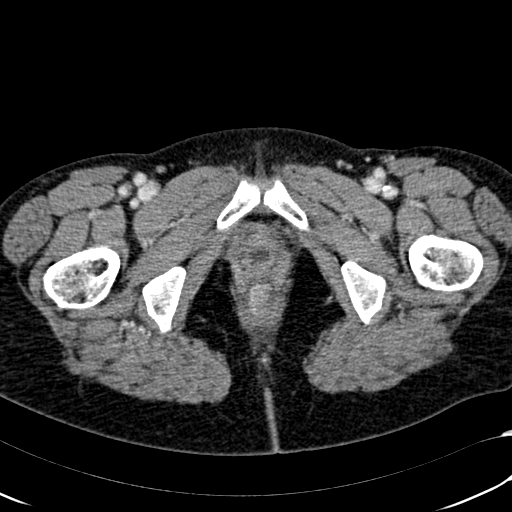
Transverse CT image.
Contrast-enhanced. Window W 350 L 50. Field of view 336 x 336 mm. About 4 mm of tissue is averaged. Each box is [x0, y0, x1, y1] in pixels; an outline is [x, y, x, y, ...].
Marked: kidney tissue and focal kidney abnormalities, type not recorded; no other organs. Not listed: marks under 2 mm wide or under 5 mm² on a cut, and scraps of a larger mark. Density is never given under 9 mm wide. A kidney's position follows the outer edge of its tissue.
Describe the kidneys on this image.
This slice is about 19 cm below the level of the kidneys and shows no kidney.